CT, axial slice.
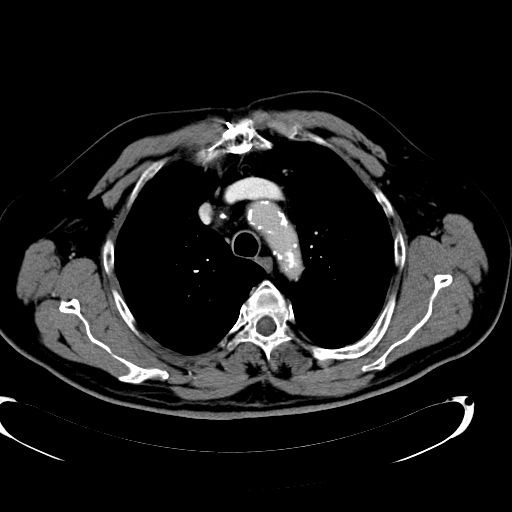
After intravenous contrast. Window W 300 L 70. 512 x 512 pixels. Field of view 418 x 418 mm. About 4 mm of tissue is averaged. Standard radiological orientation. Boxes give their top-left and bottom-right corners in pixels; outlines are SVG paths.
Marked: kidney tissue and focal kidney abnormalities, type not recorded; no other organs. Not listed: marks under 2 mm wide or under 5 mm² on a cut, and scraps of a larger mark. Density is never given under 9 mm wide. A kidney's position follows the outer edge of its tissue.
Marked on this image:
No kidney is on this slice, which lies roughly 21 cm above the level of the kidneys.